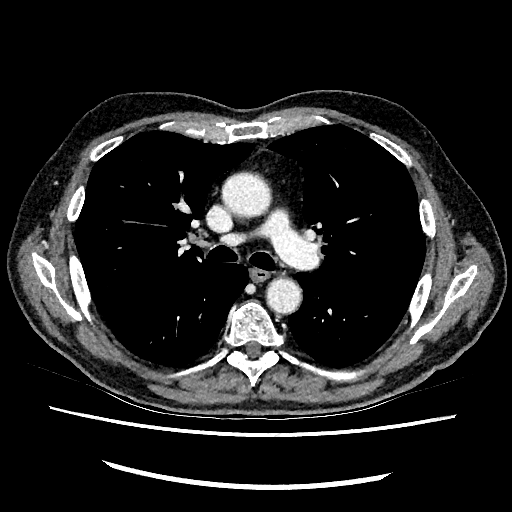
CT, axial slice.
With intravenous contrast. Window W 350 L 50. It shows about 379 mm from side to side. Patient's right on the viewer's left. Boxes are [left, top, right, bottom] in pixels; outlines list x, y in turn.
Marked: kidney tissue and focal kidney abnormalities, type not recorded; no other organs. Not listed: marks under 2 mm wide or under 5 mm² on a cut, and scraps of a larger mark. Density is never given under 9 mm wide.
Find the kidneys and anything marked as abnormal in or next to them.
The slice lies above the level of the kidneys, by roughly 17 cm; no kidney tissue is cut.